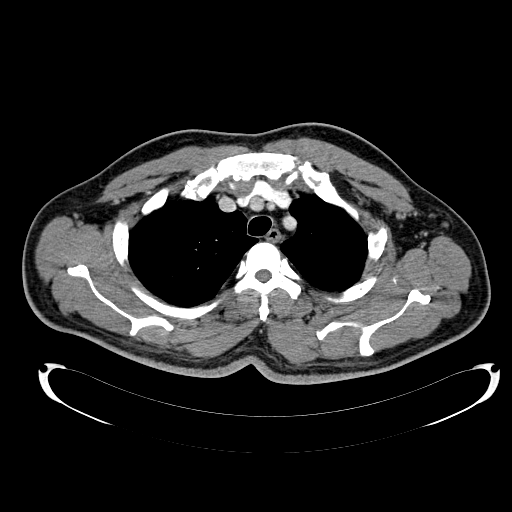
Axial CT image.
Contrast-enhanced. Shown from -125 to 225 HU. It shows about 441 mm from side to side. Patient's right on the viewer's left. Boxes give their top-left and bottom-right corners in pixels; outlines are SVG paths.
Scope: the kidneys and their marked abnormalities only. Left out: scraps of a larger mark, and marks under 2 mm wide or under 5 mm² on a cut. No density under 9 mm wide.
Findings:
The slice lies above the level of the kidneys, by about 20 cm; no kidney tissue is cut.